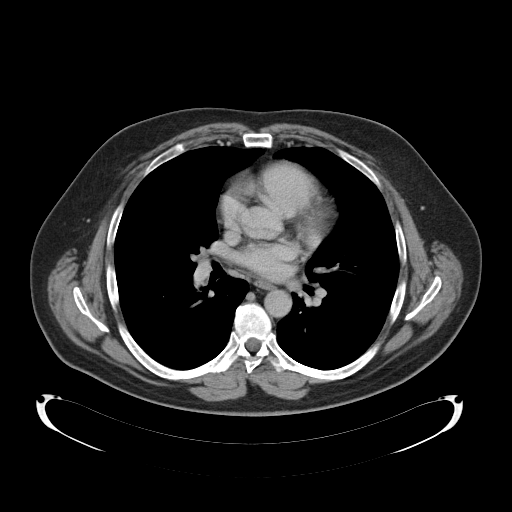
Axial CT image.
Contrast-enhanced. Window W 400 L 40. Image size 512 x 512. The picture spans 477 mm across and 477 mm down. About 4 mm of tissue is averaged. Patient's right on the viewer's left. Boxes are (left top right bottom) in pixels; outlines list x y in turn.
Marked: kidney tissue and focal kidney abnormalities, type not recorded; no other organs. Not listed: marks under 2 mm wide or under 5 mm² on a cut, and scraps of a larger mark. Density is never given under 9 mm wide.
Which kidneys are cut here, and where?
This slice is about 14 cm above the level of the kidneys and shows no kidney.
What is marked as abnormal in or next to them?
None.